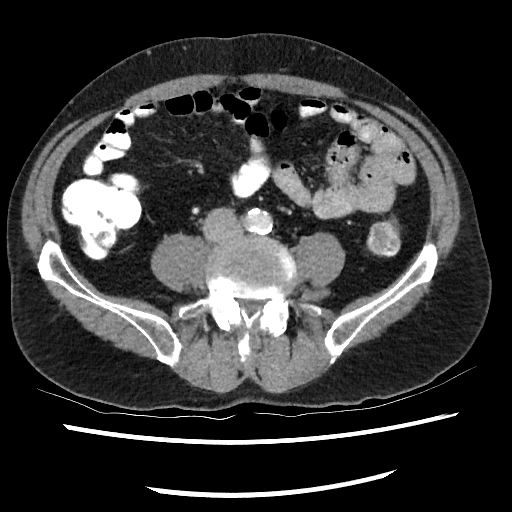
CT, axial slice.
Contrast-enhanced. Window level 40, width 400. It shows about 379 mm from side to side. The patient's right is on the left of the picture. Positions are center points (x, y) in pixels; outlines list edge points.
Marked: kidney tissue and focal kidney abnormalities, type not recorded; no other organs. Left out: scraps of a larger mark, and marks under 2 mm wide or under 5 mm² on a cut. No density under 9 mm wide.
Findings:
This slice is about 5 cm below the level of the kidneys and shows no kidney.